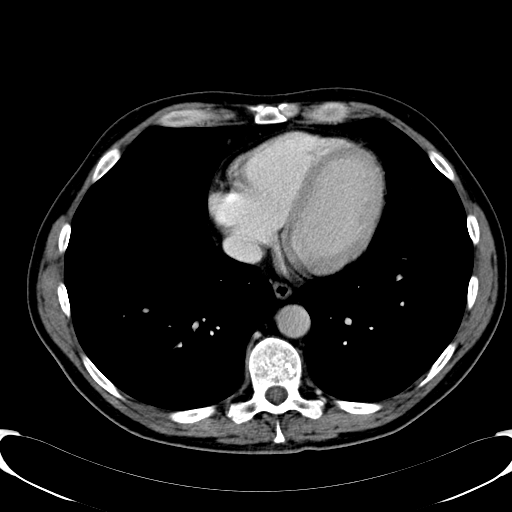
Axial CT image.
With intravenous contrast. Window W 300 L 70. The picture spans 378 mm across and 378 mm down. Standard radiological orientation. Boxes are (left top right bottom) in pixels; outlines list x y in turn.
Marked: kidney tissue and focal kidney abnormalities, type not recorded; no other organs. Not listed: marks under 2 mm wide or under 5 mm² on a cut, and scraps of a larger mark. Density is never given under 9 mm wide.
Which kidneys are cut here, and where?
This slice is about 8 cm above the level of the kidney and shows no kidney.
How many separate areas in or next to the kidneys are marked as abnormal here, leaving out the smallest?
None.